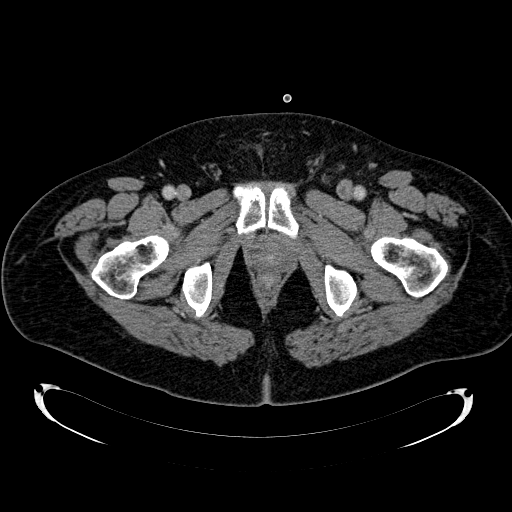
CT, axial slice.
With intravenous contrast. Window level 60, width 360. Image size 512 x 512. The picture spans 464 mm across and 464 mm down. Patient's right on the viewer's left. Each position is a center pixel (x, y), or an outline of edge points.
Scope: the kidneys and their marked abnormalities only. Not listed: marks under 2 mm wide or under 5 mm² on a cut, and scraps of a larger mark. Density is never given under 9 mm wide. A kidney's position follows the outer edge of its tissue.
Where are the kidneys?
No kidney is on this slice, which lies roughly 22 cm below the level of the kidneys.
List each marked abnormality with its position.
None.